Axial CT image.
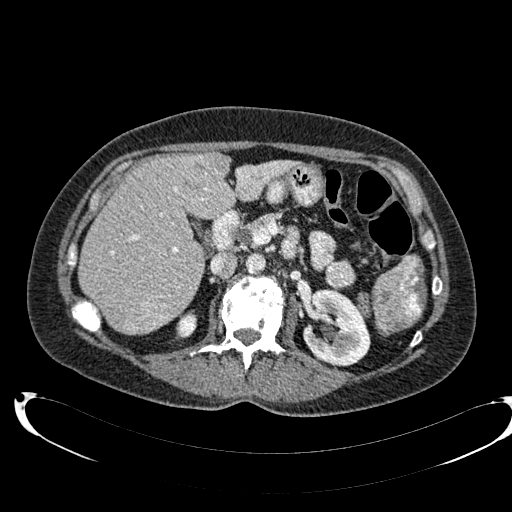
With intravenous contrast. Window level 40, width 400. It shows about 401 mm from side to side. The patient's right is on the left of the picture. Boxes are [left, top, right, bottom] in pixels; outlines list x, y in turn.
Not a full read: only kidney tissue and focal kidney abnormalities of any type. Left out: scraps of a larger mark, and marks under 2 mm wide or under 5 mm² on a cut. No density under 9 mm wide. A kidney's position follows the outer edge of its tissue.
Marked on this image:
Right kidney tissue: [176, 313, 198, 339]; the slice crosses its upper pole. Left kidney tissue: [301, 288, 372, 368].
No focal abnormality is marked in either kidney on this image.